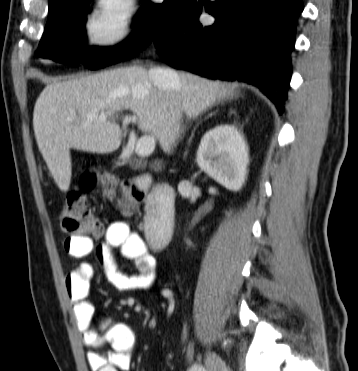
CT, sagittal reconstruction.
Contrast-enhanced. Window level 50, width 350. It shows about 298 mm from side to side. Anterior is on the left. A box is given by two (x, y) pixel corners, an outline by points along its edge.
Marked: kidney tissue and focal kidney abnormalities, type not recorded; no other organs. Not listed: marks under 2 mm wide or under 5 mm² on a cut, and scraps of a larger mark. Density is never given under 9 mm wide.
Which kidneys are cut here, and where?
Right kidney (195, 123)-(252, 193).
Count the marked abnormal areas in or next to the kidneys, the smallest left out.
None.
No focal abnormality is marked in the right kidney on this image.